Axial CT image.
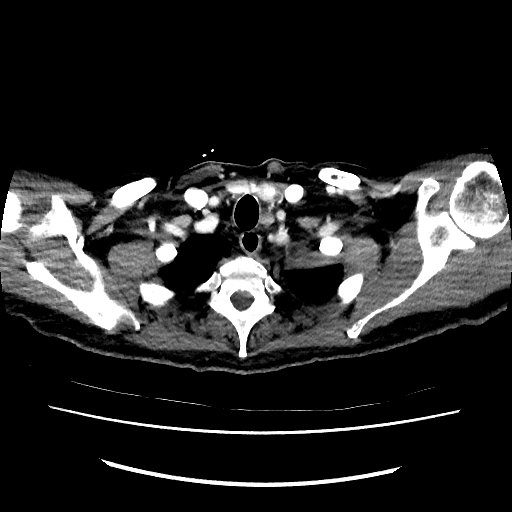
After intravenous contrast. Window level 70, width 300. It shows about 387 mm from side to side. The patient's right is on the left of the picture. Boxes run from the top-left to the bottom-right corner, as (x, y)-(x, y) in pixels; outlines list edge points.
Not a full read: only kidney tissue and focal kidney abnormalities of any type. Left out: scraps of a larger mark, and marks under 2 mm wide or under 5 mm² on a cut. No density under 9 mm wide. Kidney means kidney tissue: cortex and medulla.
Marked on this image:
No kidney is on this slice, which lies roughly 27 cm above the level of the kidney.